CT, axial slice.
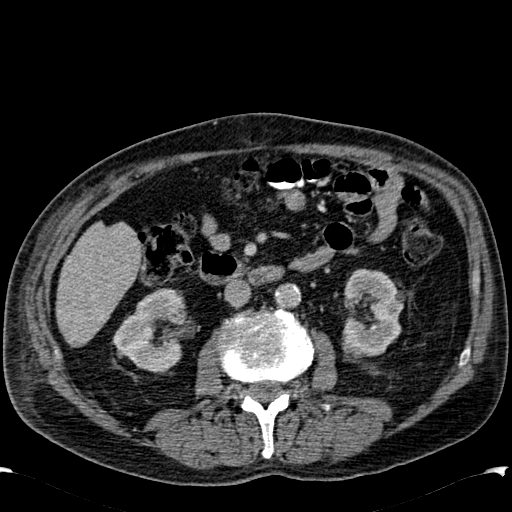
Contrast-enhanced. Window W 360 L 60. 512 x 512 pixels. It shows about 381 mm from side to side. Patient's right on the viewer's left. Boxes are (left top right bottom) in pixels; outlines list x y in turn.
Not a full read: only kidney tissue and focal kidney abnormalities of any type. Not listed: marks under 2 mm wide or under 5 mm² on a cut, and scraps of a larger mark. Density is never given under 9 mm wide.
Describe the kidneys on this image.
Right kidney tissue: outline (160 289 171 289 179 292 183 297 184 301 184 314 183 316 161 317 155 320 153 327 153 342 156 344 160 342 177 341 181 345 181 357 179 361 166 372 157 374 148 370 142 370 134 365 130 360 128 360 120 353 115 346 114 337 120 326 125 323 135 313 138 303 145 297 159 291). Left kidney tissue: outline (359 269 368 269 371 272 383 273 393 283 395 287 401 292 396 295 396 298 403 304 403 310 398 317 398 323 401 327 401 333 396 340 389 345 383 354 375 356 359 356 354 352 347 350 343 346 344 329 349 318 351 317 359 320 365 327 374 325 378 319 374 314 374 305 376 303 379 303 381 300 375 293 362 293 361 293 363 294 361 297 355 298 345 297 345 288 348 279 354 272).
[{"finding": "focal lesion", "kidney": "left", "site": "anterolateral part", "size": "0.8 x 0.7 cm", "location": "(395 291 407 303)"}]